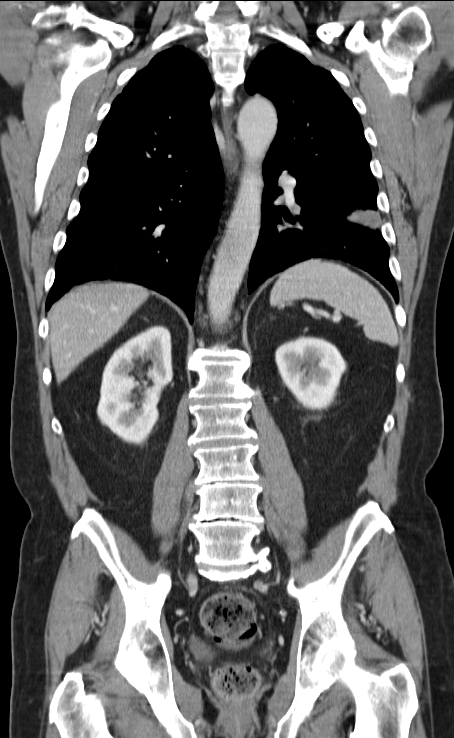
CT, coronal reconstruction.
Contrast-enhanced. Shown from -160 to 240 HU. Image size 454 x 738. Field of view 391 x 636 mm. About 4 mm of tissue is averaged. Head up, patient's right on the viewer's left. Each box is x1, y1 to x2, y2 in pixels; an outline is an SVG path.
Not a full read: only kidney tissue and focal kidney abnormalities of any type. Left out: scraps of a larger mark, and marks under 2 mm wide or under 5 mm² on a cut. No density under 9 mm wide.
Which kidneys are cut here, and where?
Right kidney x1=95 y1=324 x2=175 y2=446. The left renal parenchyma is at x1=274 y1=335 x2=348 y2=411.
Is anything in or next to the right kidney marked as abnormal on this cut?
No. No focal abnormality is marked in the right kidney on this image.
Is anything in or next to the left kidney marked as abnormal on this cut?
No. No focal abnormality is marked in the left kidney on this image.